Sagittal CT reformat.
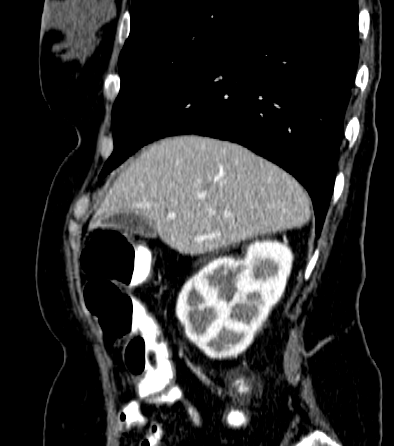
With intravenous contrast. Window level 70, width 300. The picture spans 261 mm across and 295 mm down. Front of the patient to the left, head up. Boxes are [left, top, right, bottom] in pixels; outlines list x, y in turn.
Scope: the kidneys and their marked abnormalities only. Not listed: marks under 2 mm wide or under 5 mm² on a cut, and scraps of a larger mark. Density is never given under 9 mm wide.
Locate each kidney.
Right kidney tissue: outline [263, 240, 274, 240, 291, 250, 291, 267, 281, 298, 270, 311, 266, 321, 254, 342, 246, 351, 234, 358, 211, 358, 209, 356, 206, 356, 202, 350, 185, 335, 183, 331, 179, 319, 179, 312, 177, 310, 178, 297, 182, 291, 182, 288, 197, 272, 202, 270, 216, 258, 219, 258, 221, 256, 230, 256, 236, 263, 240, 263, 245, 253, 245, 245, 248, 245, 252, 242, 261, 242].
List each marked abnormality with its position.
The right kidney shows no marked abnormality here.